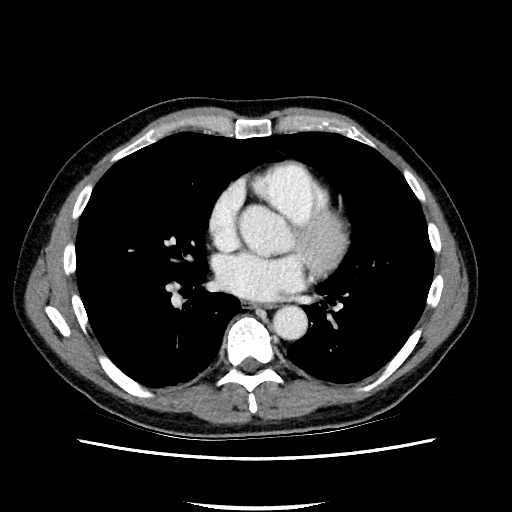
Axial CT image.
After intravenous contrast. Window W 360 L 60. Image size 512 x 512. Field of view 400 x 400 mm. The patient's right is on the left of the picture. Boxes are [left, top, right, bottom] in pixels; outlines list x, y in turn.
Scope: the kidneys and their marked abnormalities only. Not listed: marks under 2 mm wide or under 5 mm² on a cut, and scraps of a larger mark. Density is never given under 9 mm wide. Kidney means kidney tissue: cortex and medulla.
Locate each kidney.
No kidney is on this slice, which lies roughly 11 cm above the level of the kidneys.
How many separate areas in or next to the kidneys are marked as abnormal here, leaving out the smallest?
None.